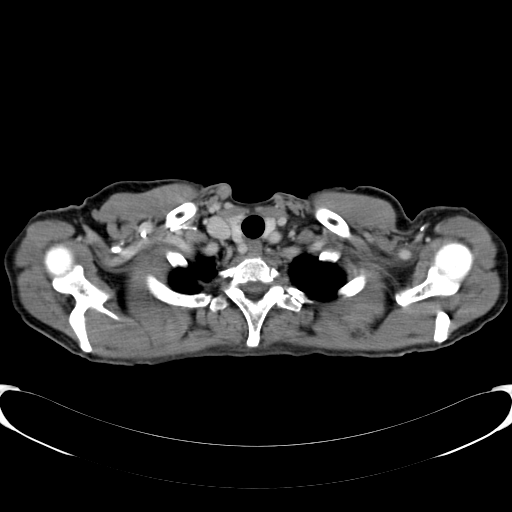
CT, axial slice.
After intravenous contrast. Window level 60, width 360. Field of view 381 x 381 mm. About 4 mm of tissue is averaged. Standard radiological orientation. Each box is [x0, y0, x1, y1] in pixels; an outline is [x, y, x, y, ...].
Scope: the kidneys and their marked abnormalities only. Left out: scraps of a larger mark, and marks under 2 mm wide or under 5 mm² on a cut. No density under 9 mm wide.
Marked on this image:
No kidney is on this slice, which lies roughly 24 cm above the level of the kidneys.